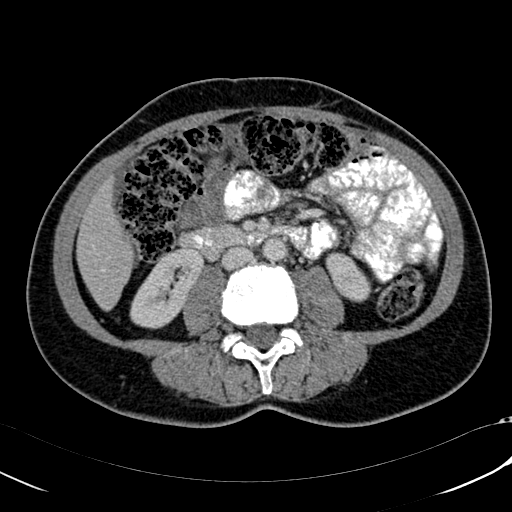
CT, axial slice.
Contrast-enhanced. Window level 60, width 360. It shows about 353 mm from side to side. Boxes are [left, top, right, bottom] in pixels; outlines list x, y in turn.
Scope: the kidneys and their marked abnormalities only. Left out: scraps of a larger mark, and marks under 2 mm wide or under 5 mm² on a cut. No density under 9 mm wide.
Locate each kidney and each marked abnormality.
Right kidney [129, 247, 205, 330], at the level of its lower pole. The left renal parenchyma is at [324, 251, 372, 304]; the slice crosses its lower pole.
No focal abnormality is marked in either kidney on this image.